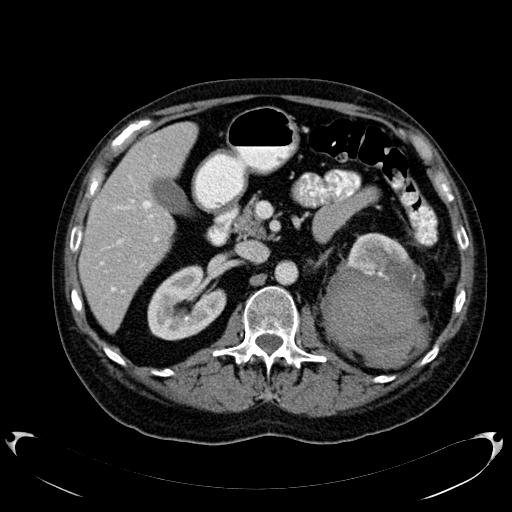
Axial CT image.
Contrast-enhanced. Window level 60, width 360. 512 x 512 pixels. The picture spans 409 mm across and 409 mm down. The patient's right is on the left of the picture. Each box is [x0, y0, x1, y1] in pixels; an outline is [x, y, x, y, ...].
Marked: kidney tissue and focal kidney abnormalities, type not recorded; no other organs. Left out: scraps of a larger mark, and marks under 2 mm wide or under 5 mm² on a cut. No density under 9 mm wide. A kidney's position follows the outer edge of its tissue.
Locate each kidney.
Right kidney [146, 265, 229, 342]; the slice crosses its mid portion. Left kidney tissue: outline [369, 233, 382, 234, 395, 240, 401, 244, 406, 250, 409, 255, 409, 260, 406, 262, 399, 262, 395, 260, 386, 259, 384, 264, 378, 268, 378, 271, 375, 274, 366, 274, 355, 268, 347, 266, 346, 265, 349, 259, 352, 247, 357, 239, 360, 236].
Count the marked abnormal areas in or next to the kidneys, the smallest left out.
One.
Abnormality of the left kidney, 94 mm, outline [385, 259, 396, 260, 400, 262, 405, 262, 410, 260, 413, 262, 420, 272, 423, 287, 421, 295, 421, 325, 423, 327, 424, 326, 426, 329, 426, 346, 424, 350, 418, 350, 417, 348, 411, 357, 405, 361, 406, 361, 403, 366, 397, 368, 372, 367, 373, 366, 369, 365, 368, 362, 356, 351, 350, 348, 342, 348, 344, 346, 334, 339, 330, 332, 330, 329, 325, 325, 324, 318, 322, 315, 322, 298, 335, 278, 337, 275, 336, 272, 339, 268, 344, 267, 346, 265, 367, 274, 374, 274, 378, 270, 378, 267, 384, 263]; attenuation near 55 HU, lower than the kidney tissue beside it (about 95 HU).
No abnormality is recorded in the right kidney on this cut.